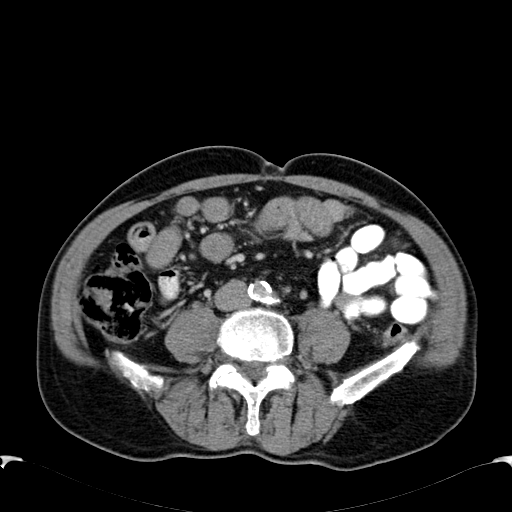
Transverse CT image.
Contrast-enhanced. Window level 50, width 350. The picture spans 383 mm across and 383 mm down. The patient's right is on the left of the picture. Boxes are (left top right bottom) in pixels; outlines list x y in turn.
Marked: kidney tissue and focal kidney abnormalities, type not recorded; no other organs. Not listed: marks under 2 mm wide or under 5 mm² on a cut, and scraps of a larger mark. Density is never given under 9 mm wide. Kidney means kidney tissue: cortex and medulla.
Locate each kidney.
This slice is less than 3 cm below the level of the kidneys and shows no kidney.
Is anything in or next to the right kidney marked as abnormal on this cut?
No.
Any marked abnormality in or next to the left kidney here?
No.